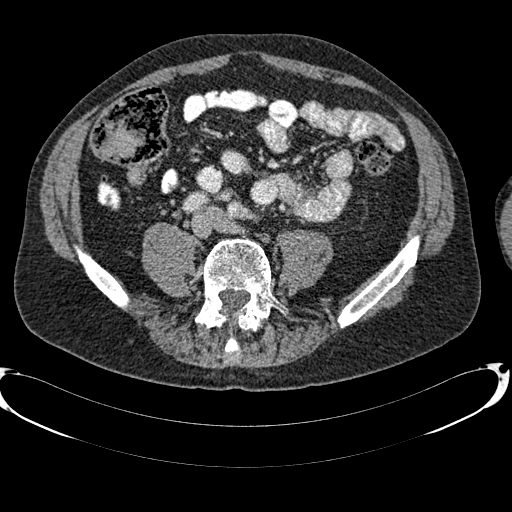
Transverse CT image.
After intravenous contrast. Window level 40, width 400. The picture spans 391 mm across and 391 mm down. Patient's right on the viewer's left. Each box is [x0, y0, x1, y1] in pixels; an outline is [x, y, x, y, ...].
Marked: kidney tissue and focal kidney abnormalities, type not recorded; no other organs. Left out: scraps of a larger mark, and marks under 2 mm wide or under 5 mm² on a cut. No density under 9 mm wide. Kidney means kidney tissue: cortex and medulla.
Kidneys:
The slice lies below the level of the kidneys, by less than 3 cm; no kidney tissue is cut.